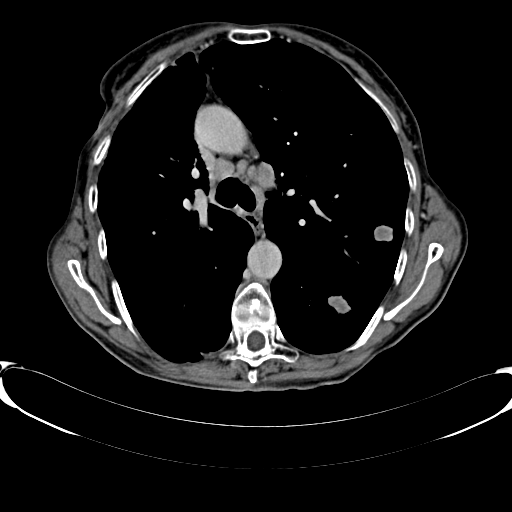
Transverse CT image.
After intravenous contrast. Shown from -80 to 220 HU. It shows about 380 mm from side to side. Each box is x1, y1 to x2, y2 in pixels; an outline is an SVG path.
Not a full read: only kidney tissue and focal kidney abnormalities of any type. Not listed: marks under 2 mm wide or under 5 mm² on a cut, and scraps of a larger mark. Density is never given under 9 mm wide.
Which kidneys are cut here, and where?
No kidney is on this slice, which lies about 13 cm above the level of the kidneys.
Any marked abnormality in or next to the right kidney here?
No.
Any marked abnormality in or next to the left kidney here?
No.